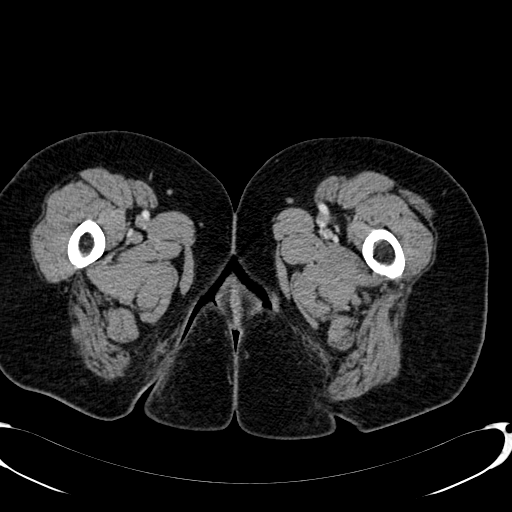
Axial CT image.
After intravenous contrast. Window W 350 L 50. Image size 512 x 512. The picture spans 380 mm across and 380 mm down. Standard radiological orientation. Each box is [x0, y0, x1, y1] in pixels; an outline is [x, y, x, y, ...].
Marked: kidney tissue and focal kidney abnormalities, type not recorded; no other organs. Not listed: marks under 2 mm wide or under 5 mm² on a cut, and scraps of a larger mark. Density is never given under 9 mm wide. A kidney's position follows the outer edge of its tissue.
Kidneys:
The slice lies below the level of the kidneys, by roughly 25 cm; no kidney tissue is cut.